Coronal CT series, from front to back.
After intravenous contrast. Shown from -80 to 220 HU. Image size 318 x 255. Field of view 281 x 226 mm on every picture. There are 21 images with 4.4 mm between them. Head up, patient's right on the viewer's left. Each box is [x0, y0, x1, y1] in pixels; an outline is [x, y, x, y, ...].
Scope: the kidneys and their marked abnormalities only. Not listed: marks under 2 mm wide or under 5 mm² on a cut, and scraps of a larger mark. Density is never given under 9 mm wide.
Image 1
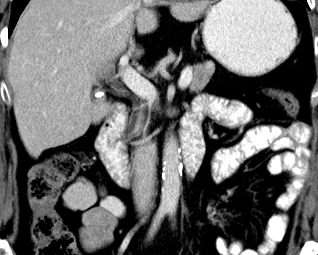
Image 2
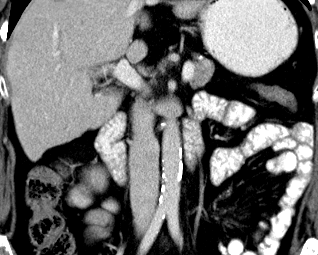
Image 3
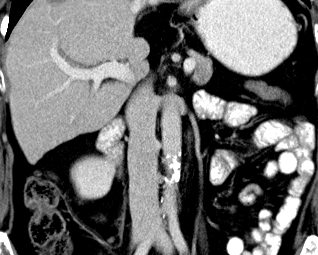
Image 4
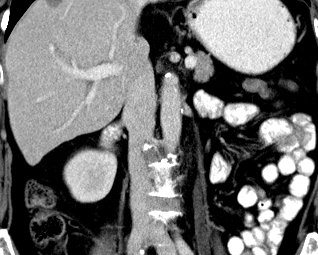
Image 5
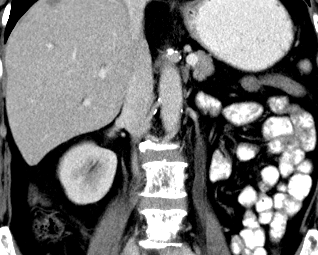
The right kidney comes into view on image 2. Image 5: right kidney [56, 141, 119, 207]. No lesion is marked on images 1 to 5.
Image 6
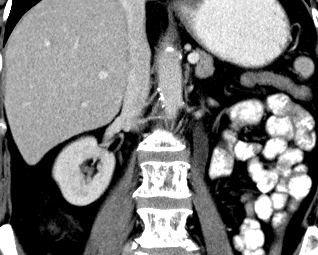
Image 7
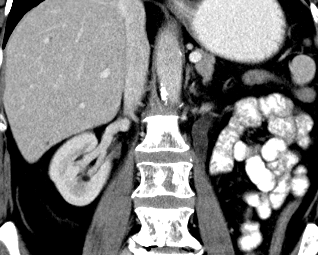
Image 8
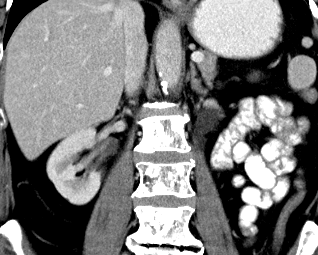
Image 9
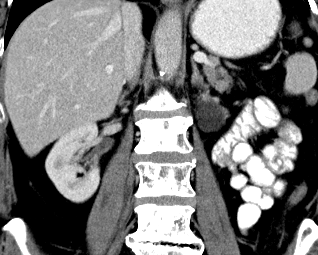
On image 9, right kidney [43, 120, 101, 204]. No lesion is marked on images 6 to 9.
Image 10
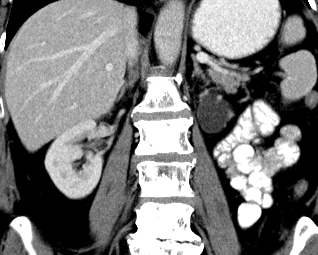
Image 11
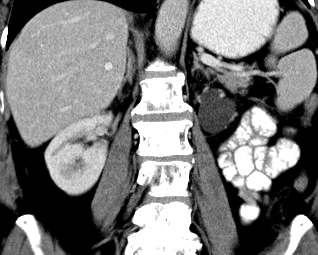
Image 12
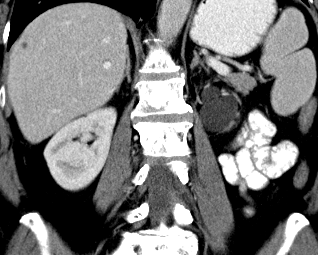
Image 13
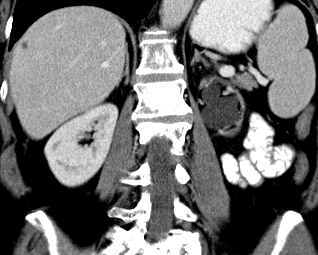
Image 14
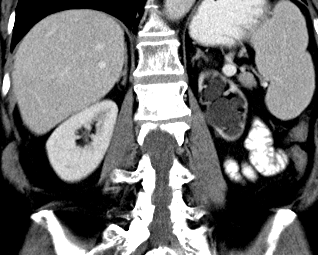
Left kidney: first seen on image 13. On image 11, right kidney [42, 112, 114, 197]. No lesion is marked on images 10 to 14.
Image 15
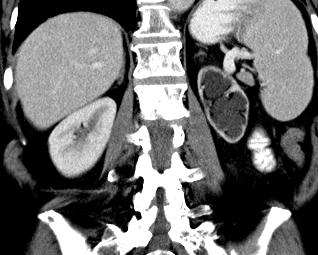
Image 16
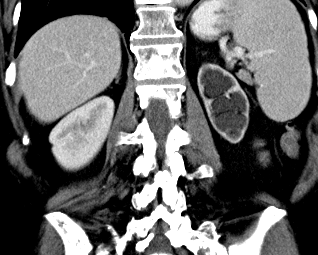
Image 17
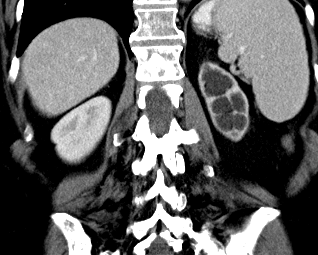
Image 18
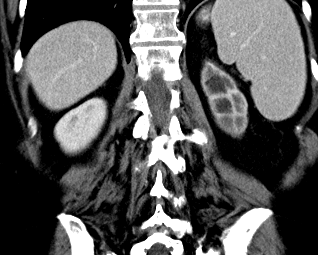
On image 15, right kidney [47, 94, 119, 178] and left kidney [195, 65, 251, 146]. Images 15 to 18: no lesion recorded.
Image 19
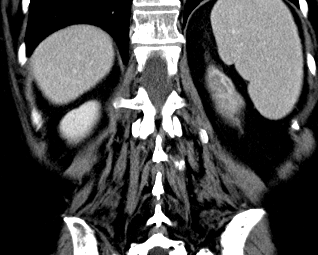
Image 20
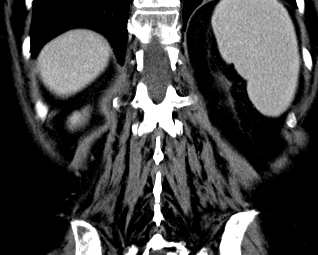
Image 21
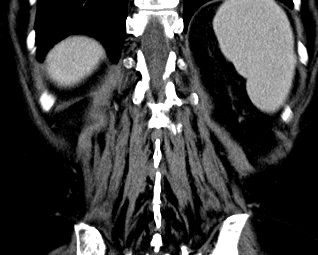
Image 19: right kidney [59, 99, 101, 142] and left kidney [204, 66, 247, 122]. No lesion is marked on images 19 to 21. The left kidney ends on image 19. Right kidney: last seen on image 20.
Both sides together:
Right kidney: about 11.5 cm long, about 160 mL of kidney tissue, no marked lesions.
The left kidney measures about 7 cm from pole to pole (tissue volume about 20 mL), with no marked lesions.